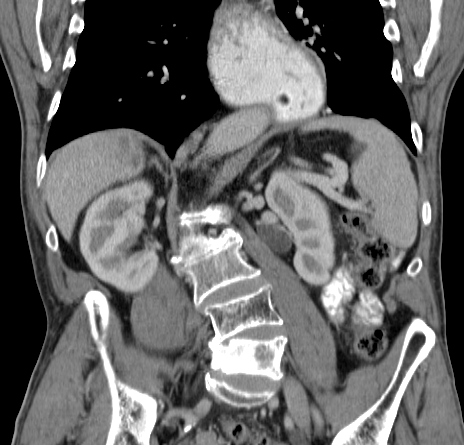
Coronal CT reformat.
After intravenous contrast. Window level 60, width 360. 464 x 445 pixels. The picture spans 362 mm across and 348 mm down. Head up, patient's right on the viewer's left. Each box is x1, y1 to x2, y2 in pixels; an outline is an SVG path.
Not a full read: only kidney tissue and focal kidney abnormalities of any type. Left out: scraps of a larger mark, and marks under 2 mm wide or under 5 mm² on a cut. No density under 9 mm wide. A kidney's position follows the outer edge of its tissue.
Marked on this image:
Right kidney tissue: outline M136 181H145L149 185L151 189V197L147 201L145 209L142 214V219L145 221L141 228L142 230L138 233L135 243L131 249L133 251H139L145 244L152 245L155 248L158 257V266L154 276L145 287L136 293L128 294L108 284L99 278L92 271L82 255L79 245V237L87 210L97 198L106 192L120 188Z. Left kidney tissue: outline M276 172H284L299 179L309 190H311L319 196L325 203L328 210L331 230L334 238L335 260L330 270V277L328 281L322 286H311L298 275L294 267V257L296 254L297 248L292 235L293 234L279 217L271 211L266 203L265 193L267 187L272 175Z.
No focal abnormality is recorded in either kidney on this cut.